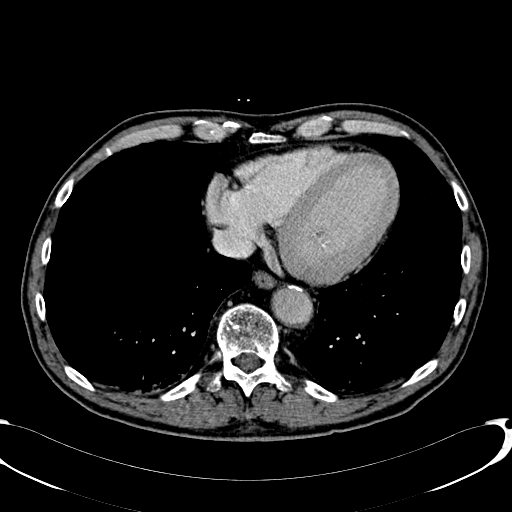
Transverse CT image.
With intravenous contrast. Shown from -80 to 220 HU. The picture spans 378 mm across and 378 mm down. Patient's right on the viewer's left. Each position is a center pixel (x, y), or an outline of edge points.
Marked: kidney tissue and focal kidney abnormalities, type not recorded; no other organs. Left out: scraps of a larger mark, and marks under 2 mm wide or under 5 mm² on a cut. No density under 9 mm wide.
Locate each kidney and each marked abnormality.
This slice is roughly 7 cm above the level of the kidneys and shows no kidney.